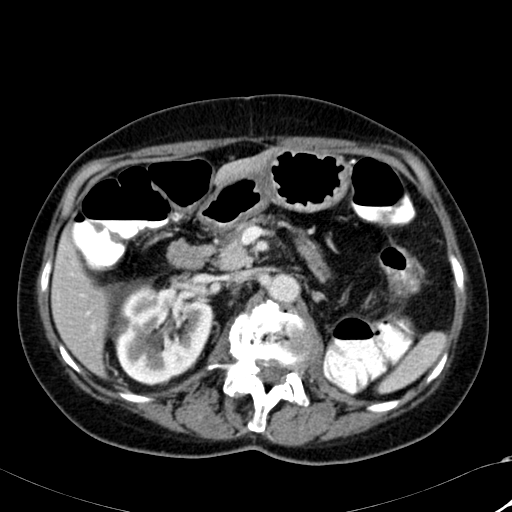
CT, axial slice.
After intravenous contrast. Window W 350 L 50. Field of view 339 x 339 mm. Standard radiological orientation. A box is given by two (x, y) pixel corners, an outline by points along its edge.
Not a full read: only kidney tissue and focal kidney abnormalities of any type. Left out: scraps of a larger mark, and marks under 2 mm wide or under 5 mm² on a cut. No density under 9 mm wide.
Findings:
Right kidney (114, 287)-(214, 386). The left renal fossa holds no kidney.
The right kidney shows no marked focal lesion here.